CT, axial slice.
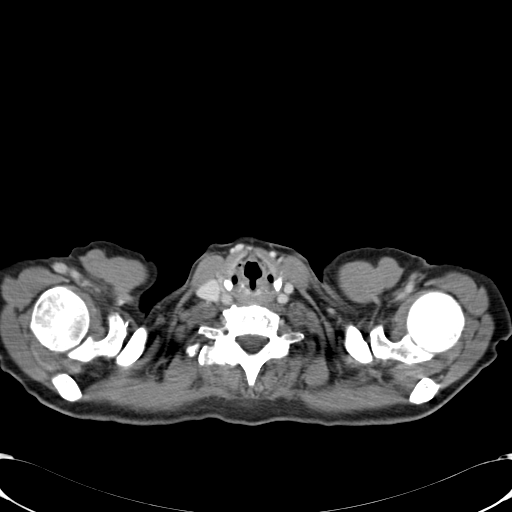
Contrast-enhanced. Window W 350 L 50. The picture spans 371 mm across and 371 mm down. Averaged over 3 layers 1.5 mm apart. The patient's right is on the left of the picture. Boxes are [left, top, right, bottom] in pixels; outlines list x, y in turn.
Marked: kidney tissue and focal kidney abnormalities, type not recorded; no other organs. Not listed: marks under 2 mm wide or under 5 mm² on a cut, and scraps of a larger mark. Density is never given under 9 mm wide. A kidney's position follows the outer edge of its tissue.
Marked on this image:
No kidney is on this slice, which lies about 31 cm above the level of the kidneys.